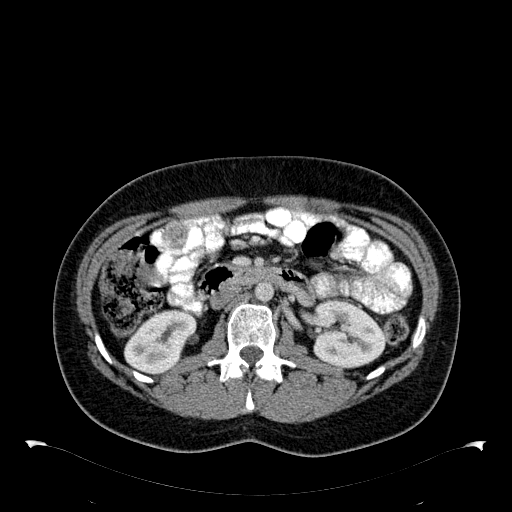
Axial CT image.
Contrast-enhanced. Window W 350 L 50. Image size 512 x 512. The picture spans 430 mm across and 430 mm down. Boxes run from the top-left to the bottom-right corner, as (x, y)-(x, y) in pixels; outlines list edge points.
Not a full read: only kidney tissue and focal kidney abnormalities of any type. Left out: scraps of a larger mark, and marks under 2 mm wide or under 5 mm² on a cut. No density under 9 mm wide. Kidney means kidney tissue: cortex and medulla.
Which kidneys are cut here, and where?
Right kidney tissue: outline (166, 311) (177, 311) (187, 313) (190, 316) (192, 316) (196, 321) (195, 332) (191, 337) (187, 339) (186, 343) (183, 345) (181, 351) (181, 358) (179, 362) (176, 364) (176, 366) (170, 369) (167, 373) (163, 374) (145, 373) (144, 371) (133, 367) (126, 360) (126, 358) (124, 357) (124, 347) (126, 347) (126, 344) (129, 342) (131, 337) (135, 334) (139, 327) (145, 321) (154, 317) (156, 314). Left kidney tissue: outline (327, 301) (344, 301) (361, 308) (379, 325) (382, 330) (383, 336) (386, 339) (386, 345) (382, 354) (376, 360) (368, 364) (365, 364) (361, 367) (344, 369) (333, 366) (332, 364) (325, 363) (319, 360) (314, 355) (313, 346) (316, 342) (317, 337) (321, 333) (344, 332) (350, 339) (350, 338) (349, 334) (341, 327) (340, 324) (329, 323) (324, 318) (316, 317) (318, 306), at the level of its mid portion.
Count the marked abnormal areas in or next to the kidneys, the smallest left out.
None.
No focal lesion is recorded in either kidney on this cut.